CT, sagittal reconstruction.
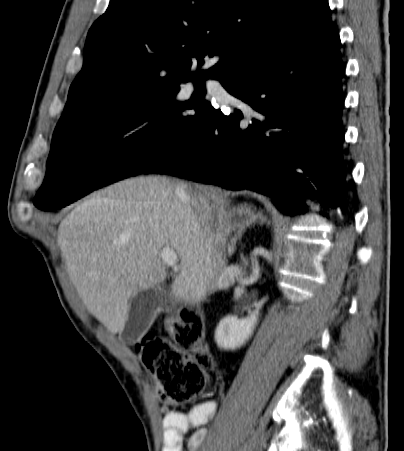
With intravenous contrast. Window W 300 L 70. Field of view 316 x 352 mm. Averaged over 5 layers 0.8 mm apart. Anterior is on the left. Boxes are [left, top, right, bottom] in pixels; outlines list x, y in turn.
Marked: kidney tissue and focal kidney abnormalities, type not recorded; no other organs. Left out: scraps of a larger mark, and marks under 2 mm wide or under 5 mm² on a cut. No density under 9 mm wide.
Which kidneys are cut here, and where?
Right kidney tissue: [214, 308, 260, 352].
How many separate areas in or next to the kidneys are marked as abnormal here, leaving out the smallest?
None.
No focal abnormality is recorded in the right kidney on this cut.